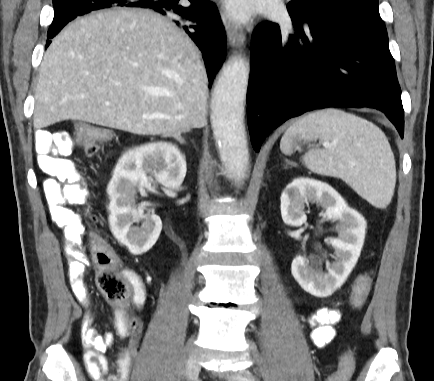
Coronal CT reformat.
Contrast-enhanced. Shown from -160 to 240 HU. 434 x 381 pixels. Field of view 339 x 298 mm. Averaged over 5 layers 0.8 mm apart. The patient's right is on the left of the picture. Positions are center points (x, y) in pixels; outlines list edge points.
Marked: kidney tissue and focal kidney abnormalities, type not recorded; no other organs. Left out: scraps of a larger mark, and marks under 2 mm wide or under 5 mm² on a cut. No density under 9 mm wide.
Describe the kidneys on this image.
Right kidney tissue: outline (157, 141) (171, 142) (178, 147) (185, 156) (187, 170) (182, 185) (178, 187) (167, 188) (159, 184) (153, 184) (146, 188) (146, 197) (140, 197) (137, 200) (140, 205) (147, 211) (145, 214) (147, 217) (150, 214) (159, 216) (162, 222) (162, 228) (159, 233) (159, 236) (149, 250) (145, 253) (133, 254) (114, 236) (110, 229) (109, 218) (107, 215) (108, 202) (105, 195) (108, 189) (107, 184) (115, 169) (117, 162) (127, 151). Left kidney tissue: outline (297, 178) (320, 180) (331, 185) (343, 196) (353, 208) (364, 215) (367, 222) (364, 246) (358, 259) (358, 262) (350, 277) (331, 296) (323, 298) (312, 296) (302, 290) (291, 272) (291, 263) (296, 255) (303, 255) (308, 260) (322, 269) (326, 270) (336, 259) (334, 253) (328, 246) (328, 242) (331, 239) (336, 238) (340, 235) (341, 229) (336, 224) (330, 222) (323, 217) (320, 214) (321, 210) (315, 204) (306, 205) (306, 213) (303, 217) (305, 222) (302, 225) (292, 226) (284, 223) (281, 214) (282, 190) (290, 181).
No lesion is recorded in either kidney on this cut.